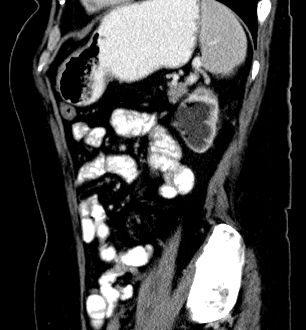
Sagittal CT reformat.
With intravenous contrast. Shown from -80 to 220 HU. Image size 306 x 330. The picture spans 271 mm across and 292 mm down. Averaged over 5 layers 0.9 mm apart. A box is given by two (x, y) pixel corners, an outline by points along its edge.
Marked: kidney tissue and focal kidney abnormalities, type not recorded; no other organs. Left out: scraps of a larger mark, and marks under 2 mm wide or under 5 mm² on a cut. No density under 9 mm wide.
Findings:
The left renal parenchyma is at (180, 85)-(222, 155).
No focal abnormality is marked in the left kidney on this image.